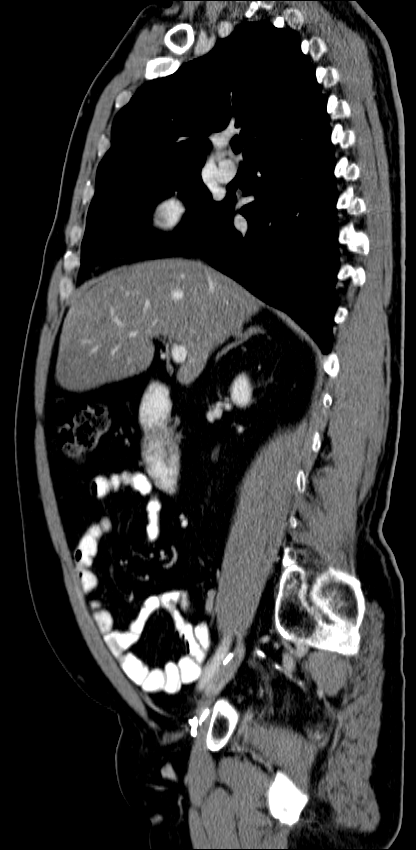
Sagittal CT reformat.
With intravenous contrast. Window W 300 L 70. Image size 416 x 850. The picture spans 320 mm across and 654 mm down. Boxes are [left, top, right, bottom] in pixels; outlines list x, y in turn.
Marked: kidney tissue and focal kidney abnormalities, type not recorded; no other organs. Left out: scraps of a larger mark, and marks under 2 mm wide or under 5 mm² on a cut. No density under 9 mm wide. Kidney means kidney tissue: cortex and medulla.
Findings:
The right renal parenchyma is at [228, 373, 254, 410].
The right kidney shows no marked abnormality here.